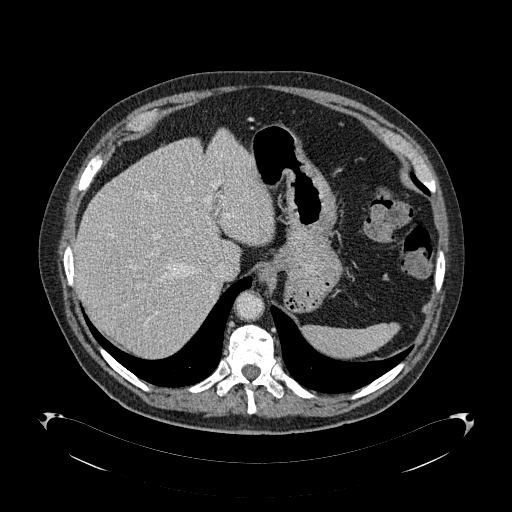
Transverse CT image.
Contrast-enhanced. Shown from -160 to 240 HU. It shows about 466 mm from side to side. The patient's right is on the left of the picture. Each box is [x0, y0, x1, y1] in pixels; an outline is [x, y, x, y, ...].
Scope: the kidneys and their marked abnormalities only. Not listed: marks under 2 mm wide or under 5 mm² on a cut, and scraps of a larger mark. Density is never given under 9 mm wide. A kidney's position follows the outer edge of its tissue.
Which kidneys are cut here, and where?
The slice lies above the level of the kidneys, by about 6 cm; no kidney tissue is cut.
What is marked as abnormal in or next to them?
None.